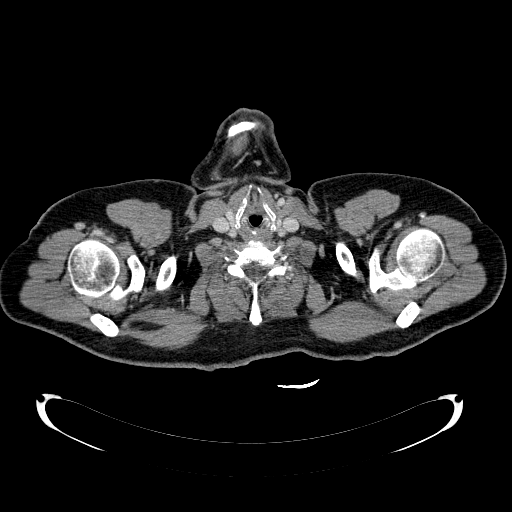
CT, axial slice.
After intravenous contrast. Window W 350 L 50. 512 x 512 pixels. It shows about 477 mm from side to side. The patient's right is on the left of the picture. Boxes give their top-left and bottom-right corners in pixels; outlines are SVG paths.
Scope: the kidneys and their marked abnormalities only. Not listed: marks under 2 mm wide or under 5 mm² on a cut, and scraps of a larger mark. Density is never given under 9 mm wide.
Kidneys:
No kidney is on this slice, which lies about 27 cm above the level of the kidneys.